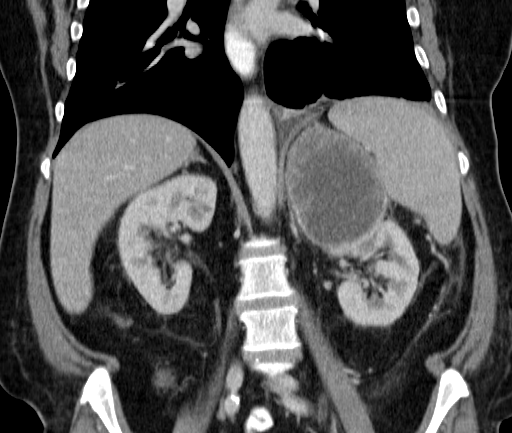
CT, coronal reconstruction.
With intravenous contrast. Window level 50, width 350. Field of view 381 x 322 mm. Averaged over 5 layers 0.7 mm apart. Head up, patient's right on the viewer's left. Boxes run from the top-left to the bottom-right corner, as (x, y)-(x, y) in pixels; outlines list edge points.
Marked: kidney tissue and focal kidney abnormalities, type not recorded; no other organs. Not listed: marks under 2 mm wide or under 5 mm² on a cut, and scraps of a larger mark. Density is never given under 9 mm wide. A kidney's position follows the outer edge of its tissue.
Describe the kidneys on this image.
The right renal parenchyma is at (116, 173)-(219, 317). Left kidney tissue: outline (379, 222) (391, 222) (396, 224) (404, 232) (411, 242) (419, 262) (418, 286) (409, 306) (403, 315) (391, 326) (361, 326) (352, 322) (344, 314) (338, 299) (338, 288) (345, 280) (354, 280) (361, 283) (363, 291) (369, 299) (377, 300) (381, 298) (383, 296) (384, 291) (387, 289) (388, 280) (376, 272) (376, 261) (377, 259) (386, 260) (390, 256) (390, 252) (387, 248) (382, 249) (379, 251) (378, 258) (364, 258) (351, 250) (346, 252) (339, 257) (334, 257) (329, 251) (338, 246) (351, 244) (365, 235) (376, 223).
Right renal focal lesion, medial part, at (204, 207)-(213, 213). 92 mm mass next to the left kidney, outline (321, 124) (327, 127) (331, 127) (335, 131) (342, 133) (364, 149) (369, 156) (378, 175) (382, 185) (383, 193) (381, 217) (367, 232) (352, 244) (331, 248) (321, 248) (315, 244) (307, 235) (308, 233) (295, 217) (288, 187) (288, 159) (292, 148) (302, 136) (304, 131); more likely arising from the adrenal gland than from the kidney; mean about 30 HU, darker than the nearby kidney tissue (about 95 HU).